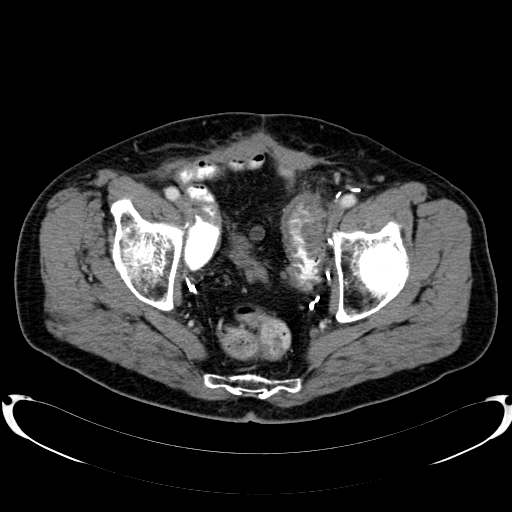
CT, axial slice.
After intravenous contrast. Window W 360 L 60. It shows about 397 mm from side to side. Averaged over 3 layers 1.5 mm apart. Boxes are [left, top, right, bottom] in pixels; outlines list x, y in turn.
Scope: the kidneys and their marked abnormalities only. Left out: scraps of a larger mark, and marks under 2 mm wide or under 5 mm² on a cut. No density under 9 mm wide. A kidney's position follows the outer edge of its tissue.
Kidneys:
This slice is roughly 14 cm below the level of the kidneys and shows no kidney.